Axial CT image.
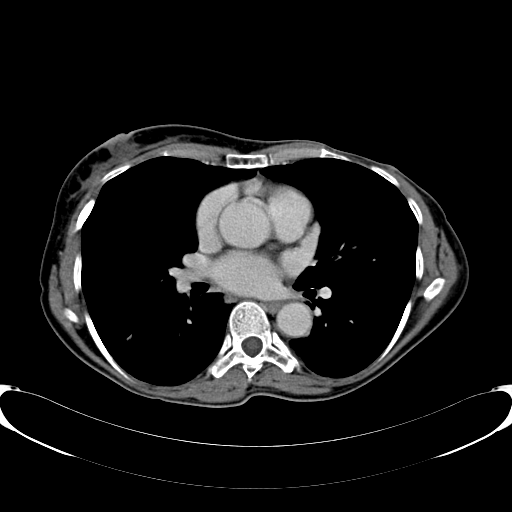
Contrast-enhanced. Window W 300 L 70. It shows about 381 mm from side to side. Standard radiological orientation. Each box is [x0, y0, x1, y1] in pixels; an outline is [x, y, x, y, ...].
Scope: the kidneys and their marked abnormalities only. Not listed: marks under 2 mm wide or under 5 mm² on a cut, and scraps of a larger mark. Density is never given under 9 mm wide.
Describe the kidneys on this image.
No kidney is on this slice, which lies about 11 cm above the level of the kidneys.